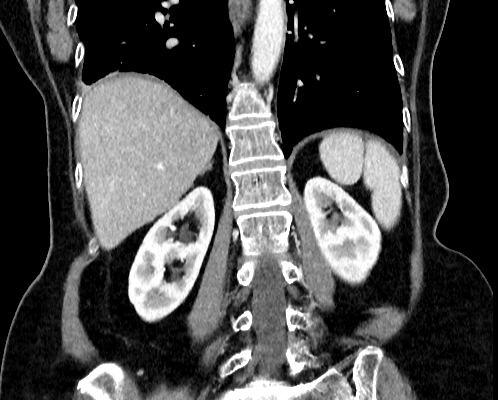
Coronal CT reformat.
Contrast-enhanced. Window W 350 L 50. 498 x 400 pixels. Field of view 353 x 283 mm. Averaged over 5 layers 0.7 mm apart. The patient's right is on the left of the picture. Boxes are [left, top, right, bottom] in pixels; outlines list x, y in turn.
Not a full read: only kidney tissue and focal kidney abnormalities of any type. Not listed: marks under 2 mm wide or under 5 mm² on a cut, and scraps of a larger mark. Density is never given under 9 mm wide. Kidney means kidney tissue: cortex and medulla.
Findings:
Right kidney tissue: [126, 184, 217, 323]. Left kidney tissue: [303, 175, 383, 283].
The left kidney shows no marked lesion here.